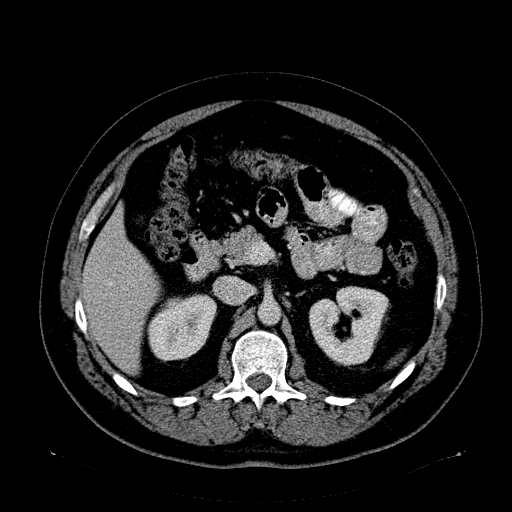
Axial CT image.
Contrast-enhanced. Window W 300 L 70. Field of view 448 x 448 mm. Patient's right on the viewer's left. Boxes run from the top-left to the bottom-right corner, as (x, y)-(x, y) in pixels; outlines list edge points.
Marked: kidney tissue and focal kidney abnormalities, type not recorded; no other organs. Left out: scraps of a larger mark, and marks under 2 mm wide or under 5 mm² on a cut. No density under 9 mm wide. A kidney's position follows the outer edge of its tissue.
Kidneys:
Right kidney tissue: outline (193, 296) (208, 296) (213, 299) (216, 305) (215, 318) (213, 323) (211, 324) (211, 328) (205, 343) (200, 347) (200, 349) (182, 359) (163, 360) (158, 358) (157, 355) (153, 352) (150, 342) (150, 326) (153, 319) (171, 301) (174, 301) (175, 299) (185, 299), at the level of its upper third. Left kidney tissue: outline (355, 287) (378, 292) (386, 298) (388, 306) (381, 330) (370, 353) (370, 357) (366, 361) (348, 365) (332, 359) (321, 348) (312, 332) (310, 312) (312, 311) (312, 307) (314, 304) (321, 301) (322, 299) (328, 299) (331, 302) (333, 302) (338, 307) (341, 314) (340, 321) (337, 325) (334, 326) (334, 335) (337, 335) (343, 340) (346, 339) (351, 333) (353, 322) (347, 315) (343, 315) (339, 306) (337, 293) (342, 289); the slice crosses its middle third.
No focal abnormality is marked in either kidney on this image.